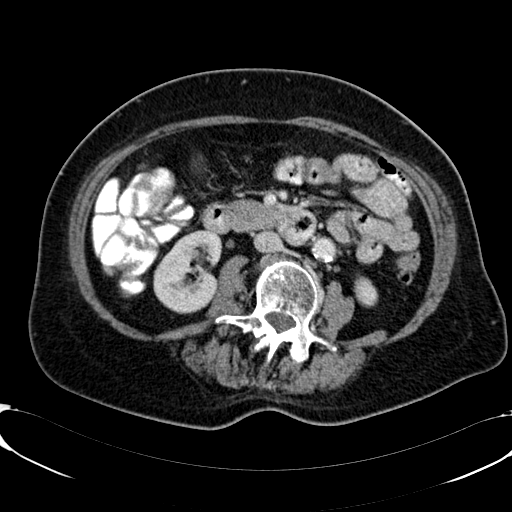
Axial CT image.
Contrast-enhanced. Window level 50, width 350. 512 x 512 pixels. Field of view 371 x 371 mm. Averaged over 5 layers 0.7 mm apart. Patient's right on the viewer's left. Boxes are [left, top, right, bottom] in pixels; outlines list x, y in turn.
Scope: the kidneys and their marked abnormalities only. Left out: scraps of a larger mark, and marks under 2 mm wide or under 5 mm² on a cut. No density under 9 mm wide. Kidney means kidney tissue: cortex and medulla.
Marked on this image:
Right kidney tissue: outline [194, 231, 211, 231, 218, 234, 222, 240, 222, 255, 221, 259, 214, 267, 206, 261, 208, 253, 202, 246, 199, 246, 195, 250, 194, 256, 189, 263, 189, 270, 185, 276, 185, 280, 189, 285, 193, 285, 203, 272, 208, 272, 216, 278, 217, 290, 212, 301, 205, 308, 202, 308, 194, 313, 179, 313, 167, 309, 159, 300, 153, 289, 153, 279, 157, 264, 179, 240]. Left kidney tissue: outline [361, 277, 370, 279, 377, 290, 377, 301, 371, 307, 364, 306, 356, 298, 355, 283, 357, 279], at the level of its lower pole.
No focal abnormality is recorded in either kidney on this cut.